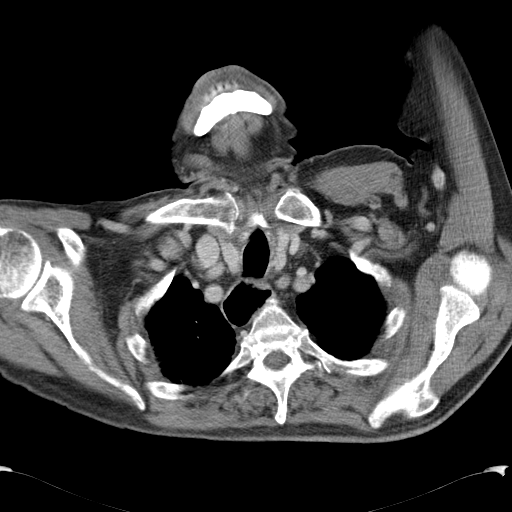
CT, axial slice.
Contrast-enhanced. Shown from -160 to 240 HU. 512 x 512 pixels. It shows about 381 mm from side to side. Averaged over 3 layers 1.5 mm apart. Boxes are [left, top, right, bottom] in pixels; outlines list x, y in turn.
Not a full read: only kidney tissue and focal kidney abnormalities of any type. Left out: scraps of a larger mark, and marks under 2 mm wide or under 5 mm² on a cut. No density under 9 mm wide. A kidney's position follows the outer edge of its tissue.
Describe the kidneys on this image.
The slice lies above the level of the kidneys, by about 24 cm; no kidney tissue is cut.